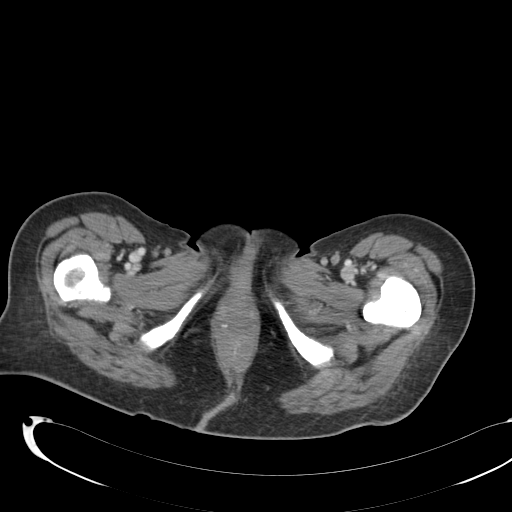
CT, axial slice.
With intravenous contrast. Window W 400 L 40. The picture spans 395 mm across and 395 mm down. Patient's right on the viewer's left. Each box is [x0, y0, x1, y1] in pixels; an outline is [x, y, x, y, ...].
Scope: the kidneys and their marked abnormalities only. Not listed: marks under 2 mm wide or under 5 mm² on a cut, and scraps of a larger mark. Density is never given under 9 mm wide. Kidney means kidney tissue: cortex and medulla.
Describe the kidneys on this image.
No kidney is on this slice, which lies roughly 20 cm below the level of the kidneys.